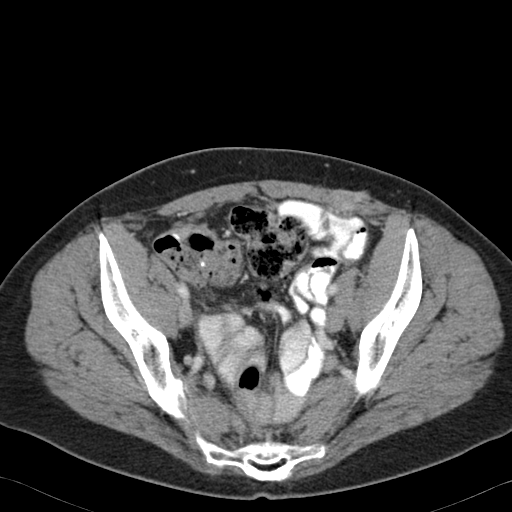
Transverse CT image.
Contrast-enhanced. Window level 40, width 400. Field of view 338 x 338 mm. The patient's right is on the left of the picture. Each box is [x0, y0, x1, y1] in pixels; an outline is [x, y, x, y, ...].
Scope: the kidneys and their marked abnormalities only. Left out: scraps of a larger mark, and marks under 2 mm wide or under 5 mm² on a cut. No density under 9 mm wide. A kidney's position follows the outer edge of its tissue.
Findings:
No kidney is on this slice, which lies roughly 10 cm below the level of the kidneys.